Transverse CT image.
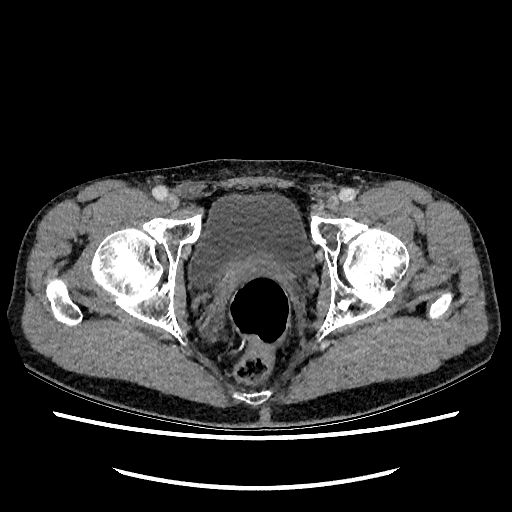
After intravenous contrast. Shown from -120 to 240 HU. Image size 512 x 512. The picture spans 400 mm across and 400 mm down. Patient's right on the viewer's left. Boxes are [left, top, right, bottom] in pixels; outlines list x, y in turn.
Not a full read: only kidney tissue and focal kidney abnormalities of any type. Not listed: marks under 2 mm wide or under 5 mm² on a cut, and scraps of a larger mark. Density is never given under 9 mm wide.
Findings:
The slice lies below the level of the kidneys, by roughly 19 cm; no kidney tissue is cut.